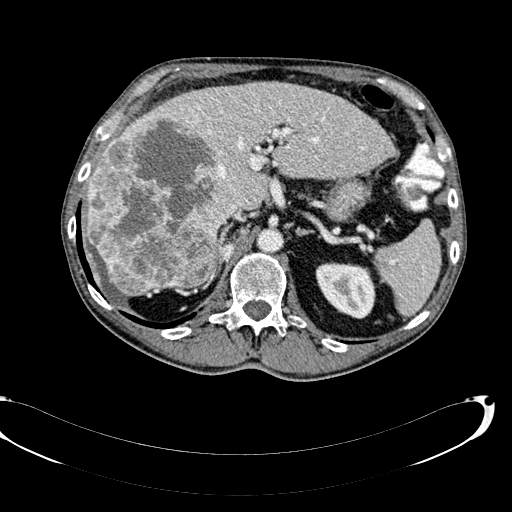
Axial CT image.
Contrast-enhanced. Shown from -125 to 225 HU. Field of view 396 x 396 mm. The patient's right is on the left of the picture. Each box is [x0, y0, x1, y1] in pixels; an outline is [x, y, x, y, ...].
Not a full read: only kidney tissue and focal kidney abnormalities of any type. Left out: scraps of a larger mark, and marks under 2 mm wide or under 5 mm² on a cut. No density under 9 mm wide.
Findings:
No right kidney on this image. Left kidney tissue: outline [323, 264, 357, 265, 366, 268, 370, 272, 372, 282, 374, 283, 375, 287, 375, 301, 371, 312, 366, 317, 356, 318, 352, 317, 351, 315, 340, 312, 326, 299, 326, 297, 323, 295, 321, 288, 319, 287, 317, 275, 315, 274, 317, 271, 318, 266]; the slice crosses its upper third.
No focal abnormality is recorded in the left kidney on this cut.